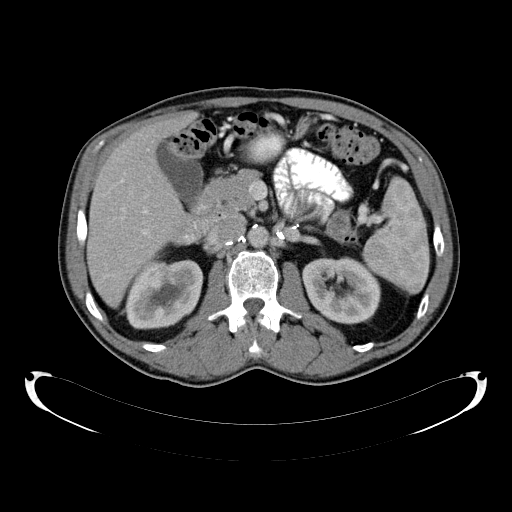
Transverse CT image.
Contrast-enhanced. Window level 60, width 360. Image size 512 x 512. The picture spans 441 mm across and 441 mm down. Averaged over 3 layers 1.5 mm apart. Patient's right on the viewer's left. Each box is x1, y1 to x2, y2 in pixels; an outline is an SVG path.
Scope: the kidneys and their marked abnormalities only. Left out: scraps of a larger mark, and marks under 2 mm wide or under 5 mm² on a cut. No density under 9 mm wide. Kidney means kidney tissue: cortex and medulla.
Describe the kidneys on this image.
Right kidney tissue: x1=123 y1=258 x2=205 y2=331. Left kidney x1=301 y1=256 x2=383 y2=326.
No focal abnormality is marked in the left kidney on this image.